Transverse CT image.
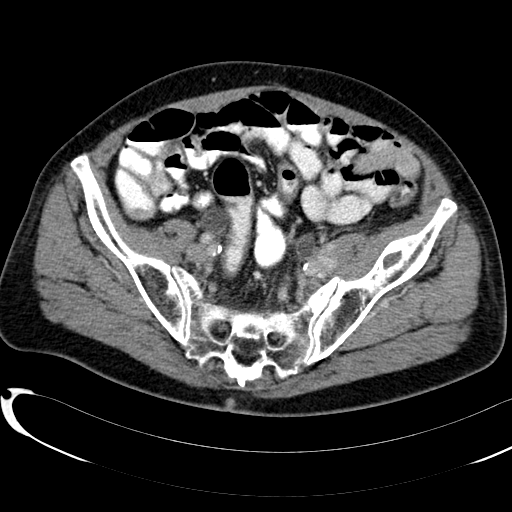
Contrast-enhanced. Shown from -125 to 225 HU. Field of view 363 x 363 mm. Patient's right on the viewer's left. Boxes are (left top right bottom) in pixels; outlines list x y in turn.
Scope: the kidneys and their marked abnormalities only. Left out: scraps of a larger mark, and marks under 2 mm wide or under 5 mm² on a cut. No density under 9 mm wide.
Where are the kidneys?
The slice lies below the level of the kidneys, by roughly 6 cm; no kidney tissue is cut.
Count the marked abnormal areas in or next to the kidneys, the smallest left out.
None.